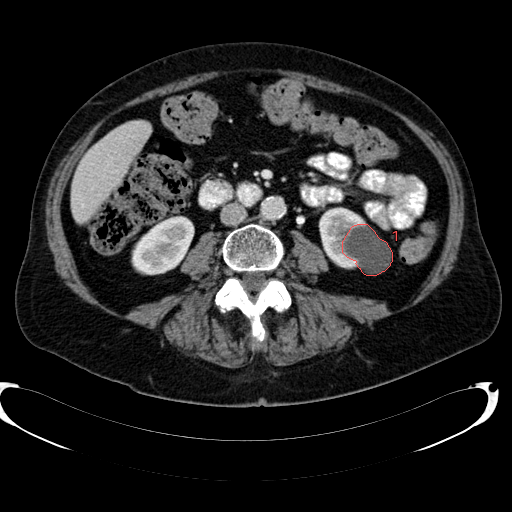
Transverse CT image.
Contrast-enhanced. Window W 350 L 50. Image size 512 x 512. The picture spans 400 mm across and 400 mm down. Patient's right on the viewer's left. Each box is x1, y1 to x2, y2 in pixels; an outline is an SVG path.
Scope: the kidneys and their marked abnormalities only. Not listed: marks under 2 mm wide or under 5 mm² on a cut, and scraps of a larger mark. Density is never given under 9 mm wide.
Right kidney tissue: x1=131 y1=214 x2=197 y2=277, cut through its lower third. Left kidney tissue: outline M335 208H344L352 211L361 217L367 225L353 228L344 242V252L348 256L356 259L358 261L357 263L362 270L355 267L353 269H346L344 267L338 266L328 257L325 252L320 234L319 222L326 211Z, cut through its lower third.
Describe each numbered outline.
1. 41 x 30 mm focal abnormality of the left kidney, posterolateral part, about 10 HU inside, close to water in density.